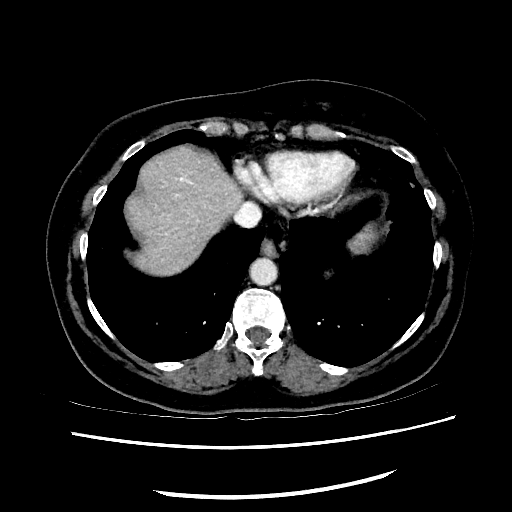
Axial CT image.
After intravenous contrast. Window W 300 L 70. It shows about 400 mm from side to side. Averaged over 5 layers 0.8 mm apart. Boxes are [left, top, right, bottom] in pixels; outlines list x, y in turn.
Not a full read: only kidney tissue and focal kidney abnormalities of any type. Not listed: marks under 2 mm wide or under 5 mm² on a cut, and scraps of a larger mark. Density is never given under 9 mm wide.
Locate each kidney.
The slice lies above the level of the kidneys, by about 3 cm; no kidney tissue is cut.
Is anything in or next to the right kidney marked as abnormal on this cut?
No.
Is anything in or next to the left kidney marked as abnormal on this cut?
No.